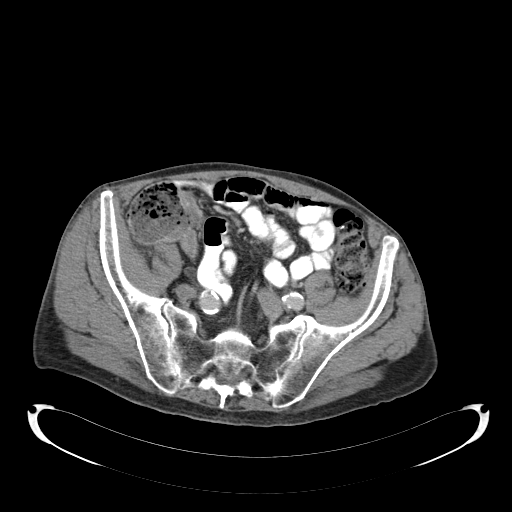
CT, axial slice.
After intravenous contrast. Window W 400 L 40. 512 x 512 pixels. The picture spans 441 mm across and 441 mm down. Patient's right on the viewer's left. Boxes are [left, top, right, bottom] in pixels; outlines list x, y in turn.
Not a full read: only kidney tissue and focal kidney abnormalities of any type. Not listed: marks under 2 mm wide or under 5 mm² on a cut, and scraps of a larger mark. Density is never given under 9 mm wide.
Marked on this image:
No kidney is on this slice, which lies roughly 4 cm below the level of the kidneys.